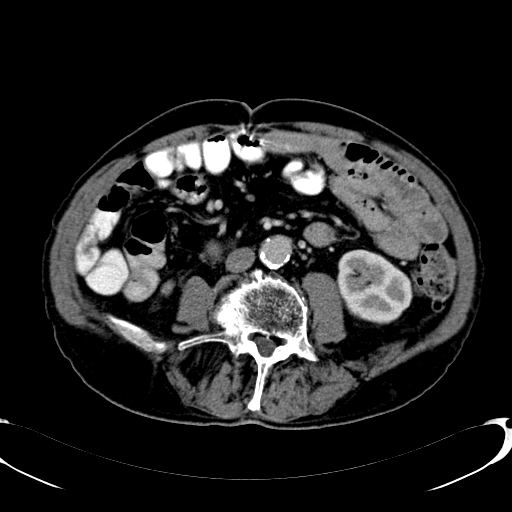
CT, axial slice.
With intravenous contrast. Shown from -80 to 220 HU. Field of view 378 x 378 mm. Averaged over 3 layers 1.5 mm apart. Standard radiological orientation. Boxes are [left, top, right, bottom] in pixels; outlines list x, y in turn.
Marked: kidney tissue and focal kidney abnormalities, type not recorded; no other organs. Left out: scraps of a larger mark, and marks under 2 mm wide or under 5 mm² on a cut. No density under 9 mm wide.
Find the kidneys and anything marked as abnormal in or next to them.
Right kidney [161, 278, 175, 295]. Left kidney tissue: outline [354, 250, 365, 250, 377, 253, 378, 255, 385, 257, 395, 267, 404, 272, 408, 276, 410, 286, 412, 287, 412, 301, 401, 314, 401, 316, 396, 320, 390, 322, 368, 321, 356, 316, 348, 309, 347, 304, 345, 303, 343, 296, 341, 295, 337, 278, 339, 277, 339, 263, 341, 257, 345, 253], at the level of its lower pole.
No abnormality is recorded in either kidney on this cut.